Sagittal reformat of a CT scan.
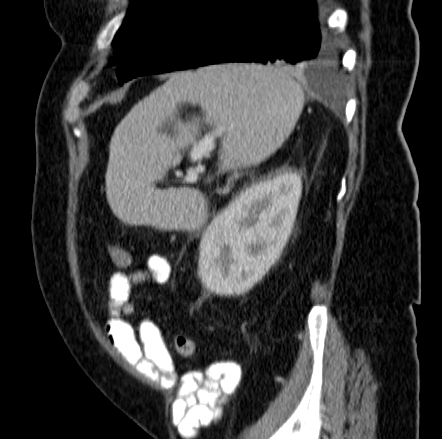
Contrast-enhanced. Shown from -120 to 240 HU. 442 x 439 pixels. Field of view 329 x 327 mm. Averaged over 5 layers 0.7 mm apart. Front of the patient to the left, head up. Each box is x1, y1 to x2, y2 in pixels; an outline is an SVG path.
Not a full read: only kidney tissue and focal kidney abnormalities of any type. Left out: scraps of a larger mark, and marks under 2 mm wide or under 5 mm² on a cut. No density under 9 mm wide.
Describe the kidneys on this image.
The left renal parenchyma is at x1=197 y1=171 x2=304 y2=299.